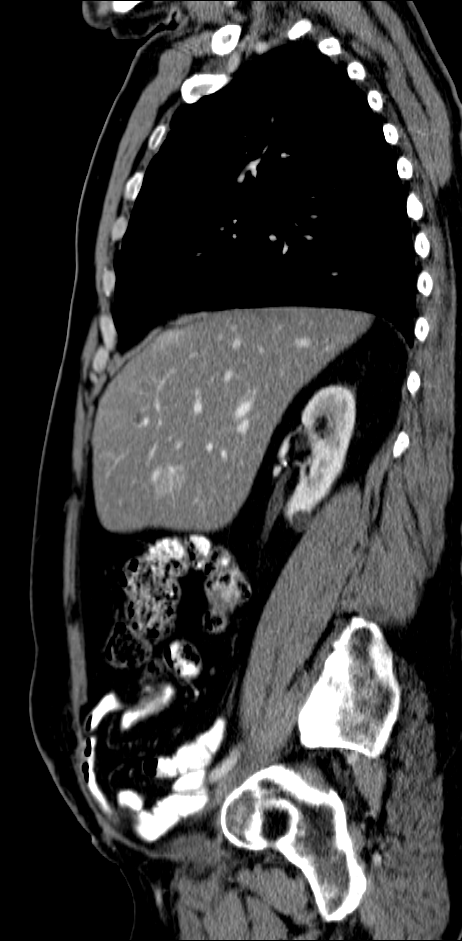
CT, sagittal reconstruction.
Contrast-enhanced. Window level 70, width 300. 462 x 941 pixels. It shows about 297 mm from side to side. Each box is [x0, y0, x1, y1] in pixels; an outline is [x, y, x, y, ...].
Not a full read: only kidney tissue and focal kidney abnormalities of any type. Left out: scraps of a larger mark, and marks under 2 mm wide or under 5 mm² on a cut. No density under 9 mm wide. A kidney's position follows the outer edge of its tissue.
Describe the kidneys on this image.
Right kidney tissue: outline [330, 385, 343, 385, 351, 393, 353, 397, 355, 403, 355, 423, 353, 427, 352, 436, 347, 452, 344, 457, 341, 472, 335, 483, 326, 495, 318, 502, 311, 514, 305, 511, 297, 511, 291, 521, 288, 518, 287, 509, 292, 499, 292, 496, 302, 479, 309, 475, 312, 465, 318, 453, 318, 451, 315, 448, 316, 441, 310, 438, 308, 431, 302, 422, 303, 412, 315, 395].
| Finding | Site and notes | Size | Density | Location |
|---|---|---|---|---|
| focal abnormality, right kidney | lower third | 15 by 14 mm | attenuation near 5 HU, near water density | [290, 510, 315, 533] |